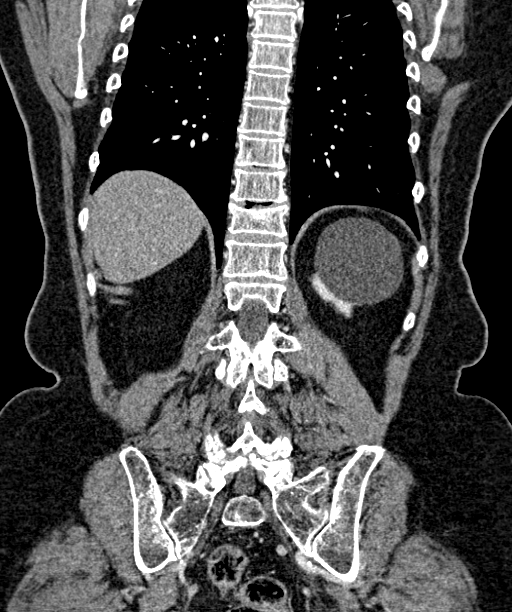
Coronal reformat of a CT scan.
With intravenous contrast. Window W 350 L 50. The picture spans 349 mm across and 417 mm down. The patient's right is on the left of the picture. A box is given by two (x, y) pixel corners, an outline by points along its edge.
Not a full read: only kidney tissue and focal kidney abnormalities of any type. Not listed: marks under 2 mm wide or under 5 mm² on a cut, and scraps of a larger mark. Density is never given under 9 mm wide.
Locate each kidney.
The right kidney is not seen on this cut. Left kidney tissue: outline (316, 274) (320, 276) (322, 280) (336, 297) (345, 302) (357, 305) (353, 310) (351, 315) (345, 316) (340, 311) (336, 309) (331, 303) (322, 298) (313, 284) (313, 278).
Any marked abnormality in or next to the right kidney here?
No.
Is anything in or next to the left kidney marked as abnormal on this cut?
Yes. 6.5 x 5.7 cm abnormality of the left kidney, outline (345, 218) (369, 219) (385, 229) (400, 245) (403, 258) (403, 277) (400, 285) (391, 297) (372, 304) (346, 303) (336, 298) (318, 276) (315, 267) (315, 256) (317, 244) (322, 230) (334, 221); about 5 HU inside, near water density, darker than the nearby kidney tissue (about 140 HU).